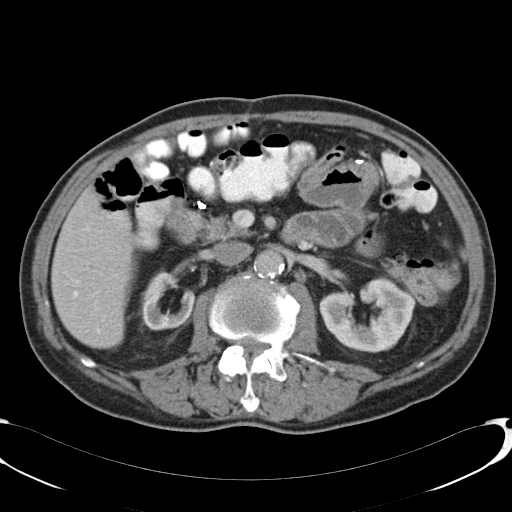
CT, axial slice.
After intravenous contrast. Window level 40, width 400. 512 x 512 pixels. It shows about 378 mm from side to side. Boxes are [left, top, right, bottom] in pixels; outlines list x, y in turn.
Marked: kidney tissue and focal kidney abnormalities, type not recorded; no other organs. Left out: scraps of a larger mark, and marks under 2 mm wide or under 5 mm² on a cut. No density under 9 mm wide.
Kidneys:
Right kidney tissue: outline [159, 274, 167, 274, 174, 279, 173, 283, 169, 283, 165, 286, 159, 294, 159, 300, 157, 303, 161, 307, 161, 311, 163, 314, 170, 316, 175, 312, 181, 311, 184, 307, 184, 293, 186, 291, 192, 292, 195, 297, 194, 306, 192, 308, 190, 317, 179, 327, 171, 329, 153, 330, 150, 329, 152, 327, 148, 324, 145, 319, 144, 306, 146, 304, 146, 290, 150, 286, 152, 281]. Left kidney tissue: outline [382, 278, 390, 280, 391, 282, 396, 284, 399, 289, 405, 291, 414, 299, 412, 320, 406, 327, 404, 335, 401, 337, 401, 339, 397, 342, 397, 344, 394, 347, 384, 349, 383, 351, 378, 352, 360, 351, 359, 349, 347, 347, 346, 345, 340, 343, 337, 340, 337, 338, 326, 328, 324, 318, 321, 314, 320, 303, 326, 295, 333, 293, 348, 293, 354, 298, 354, 305, 352, 306, 351, 312, 352, 316, 354, 317, 355, 323, 357, 325, 367, 326, 368, 328, 374, 318, 377, 318, 381, 315, 383, 310, 382, 308, 378, 307, 377, 304, 374, 302, 370, 303, 362, 301, 362, 298, 360, 297, 360, 291, 371, 280].
No focal abnormality is recorded in either kidney on this cut.